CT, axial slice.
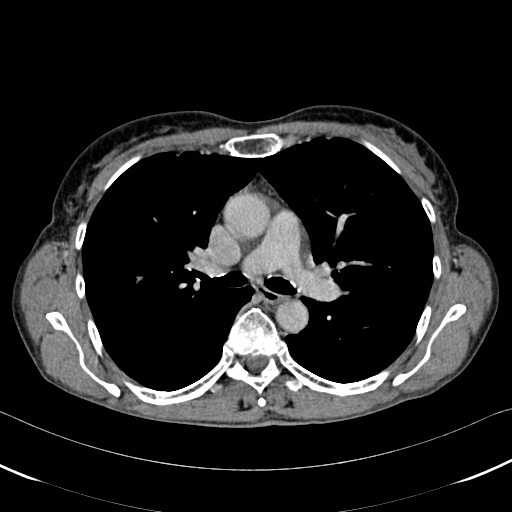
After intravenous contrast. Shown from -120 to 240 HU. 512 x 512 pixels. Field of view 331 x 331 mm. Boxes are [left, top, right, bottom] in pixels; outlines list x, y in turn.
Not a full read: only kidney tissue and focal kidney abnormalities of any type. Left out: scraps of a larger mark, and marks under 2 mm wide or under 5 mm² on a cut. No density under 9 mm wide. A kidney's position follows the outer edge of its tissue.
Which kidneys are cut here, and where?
This slice is roughly 15 cm above the level of the kidneys and shows no kidney.
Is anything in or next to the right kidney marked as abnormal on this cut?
No.
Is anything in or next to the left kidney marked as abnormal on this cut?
No.